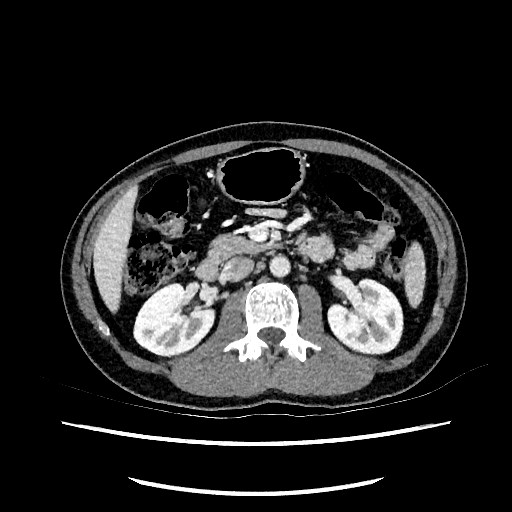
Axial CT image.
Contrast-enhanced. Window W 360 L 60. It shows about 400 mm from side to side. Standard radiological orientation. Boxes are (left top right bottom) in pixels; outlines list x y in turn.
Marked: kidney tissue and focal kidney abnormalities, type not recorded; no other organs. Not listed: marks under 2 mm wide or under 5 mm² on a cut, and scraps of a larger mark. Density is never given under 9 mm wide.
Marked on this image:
Right kidney tissue: (132 282 217 358); the slice crosses its middle third. The left renal parenchyma is at (326 277 405 356); the slice crosses its middle third.
No focal abnormality is marked in either kidney on this image.